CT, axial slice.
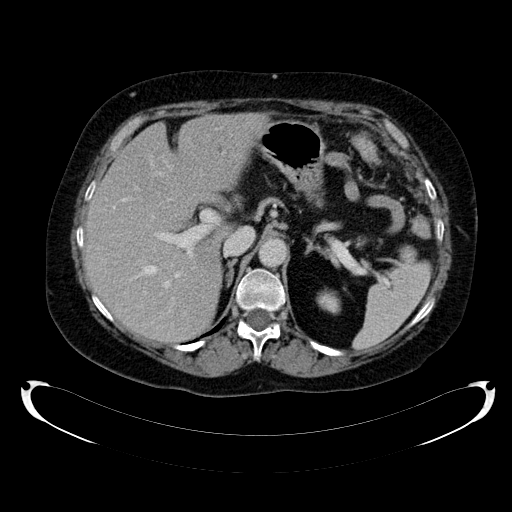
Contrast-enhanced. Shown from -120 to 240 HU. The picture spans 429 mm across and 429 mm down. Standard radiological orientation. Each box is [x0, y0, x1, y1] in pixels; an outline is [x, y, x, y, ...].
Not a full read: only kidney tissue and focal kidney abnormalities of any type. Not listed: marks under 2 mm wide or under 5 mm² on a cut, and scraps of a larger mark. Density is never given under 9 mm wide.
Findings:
The right kidney is not seen on this cut. Left kidney [315, 289, 342, 315], at the level of its upper pole.
No focal abnormality is marked in the left kidney on this image.